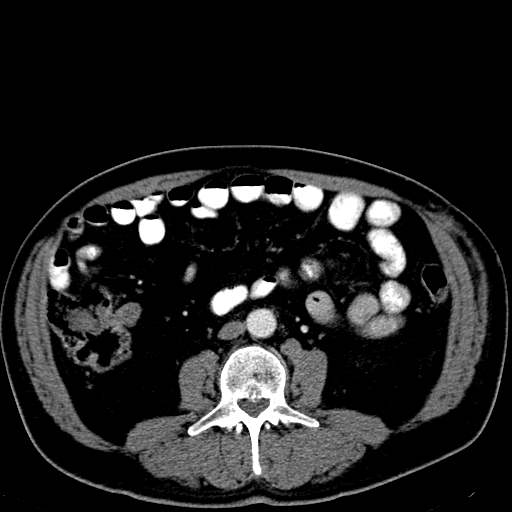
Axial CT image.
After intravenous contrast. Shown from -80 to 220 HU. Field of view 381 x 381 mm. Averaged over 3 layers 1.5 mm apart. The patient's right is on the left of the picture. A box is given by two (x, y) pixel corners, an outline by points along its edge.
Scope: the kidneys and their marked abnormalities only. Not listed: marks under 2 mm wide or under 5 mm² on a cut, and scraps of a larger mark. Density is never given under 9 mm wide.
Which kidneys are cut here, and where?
The slice lies below the level of the kidneys, by less than 3 cm; no kidney tissue is cut.
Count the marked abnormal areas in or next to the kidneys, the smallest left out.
None.